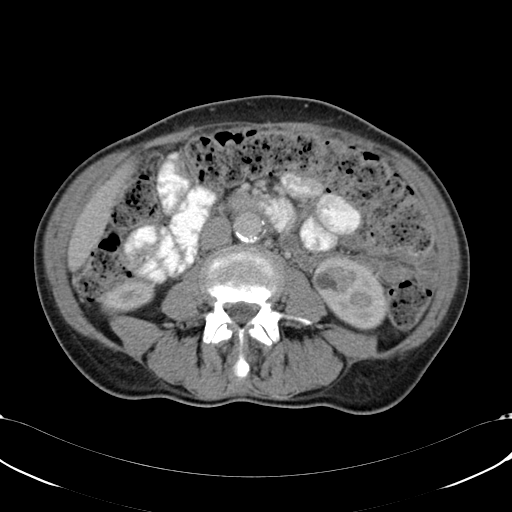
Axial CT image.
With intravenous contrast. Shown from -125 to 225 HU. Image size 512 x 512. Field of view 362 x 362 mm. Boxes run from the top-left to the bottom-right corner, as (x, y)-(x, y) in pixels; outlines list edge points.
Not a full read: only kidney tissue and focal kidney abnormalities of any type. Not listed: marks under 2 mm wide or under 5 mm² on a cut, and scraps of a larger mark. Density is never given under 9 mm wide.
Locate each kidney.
Right kidney tissue: outline (129, 280) (143, 280) (150, 284) (154, 291) (152, 300) (146, 305) (133, 310) (118, 313) (106, 311) (102, 305) (102, 299) (104, 295) (113, 287), cut through its lower pole. Left kidney tissue: outline (334, 259) (350, 260) (360, 264) (366, 268) (383, 289) (385, 297) (385, 315) (382, 322) (376, 327) (359, 328) (342, 320) (326, 303) (320, 294) (316, 292) (313, 283) (313, 275) (316, 268) (321, 264), at the level of its lower pole.
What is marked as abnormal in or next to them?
- The left kidney has a lesion of 15 x 11 mm, medial part, at (315, 272)-(338, 291); attenuation near 10 HU, close to water in density, hypodense to the adjacent parenchyma (85 HU).
No focal abnormality is marked in the right kidney on this image.